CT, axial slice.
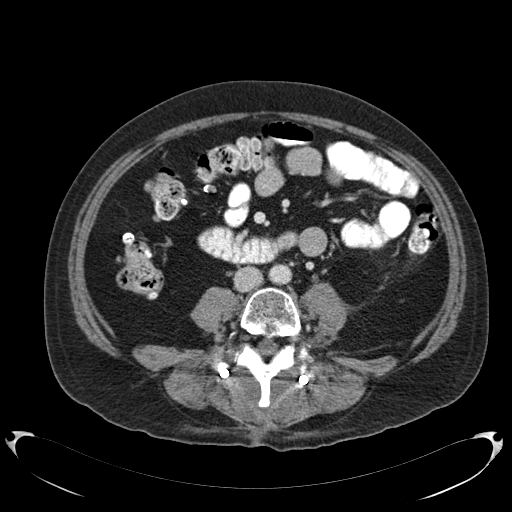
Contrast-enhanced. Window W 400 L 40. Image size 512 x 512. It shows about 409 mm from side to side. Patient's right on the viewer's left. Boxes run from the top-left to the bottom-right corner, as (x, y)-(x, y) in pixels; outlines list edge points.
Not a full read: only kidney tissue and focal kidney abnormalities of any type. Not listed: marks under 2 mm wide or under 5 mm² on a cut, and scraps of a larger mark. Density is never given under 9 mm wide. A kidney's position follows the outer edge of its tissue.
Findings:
No kidney is on this slice, which lies less than 3 cm below the level of the kidneys.